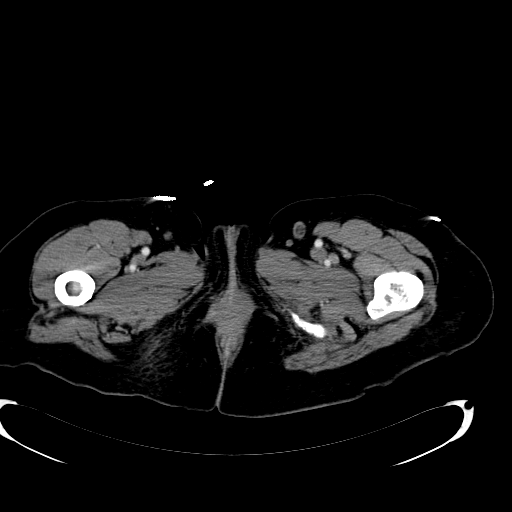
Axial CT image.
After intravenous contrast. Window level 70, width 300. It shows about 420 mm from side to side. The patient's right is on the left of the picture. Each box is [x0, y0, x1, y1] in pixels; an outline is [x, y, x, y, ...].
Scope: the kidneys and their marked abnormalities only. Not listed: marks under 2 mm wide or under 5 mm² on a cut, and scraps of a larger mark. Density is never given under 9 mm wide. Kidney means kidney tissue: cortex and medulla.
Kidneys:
The slice lies below the level of the kidneys, by roughly 25 cm; no kidney tissue is cut.